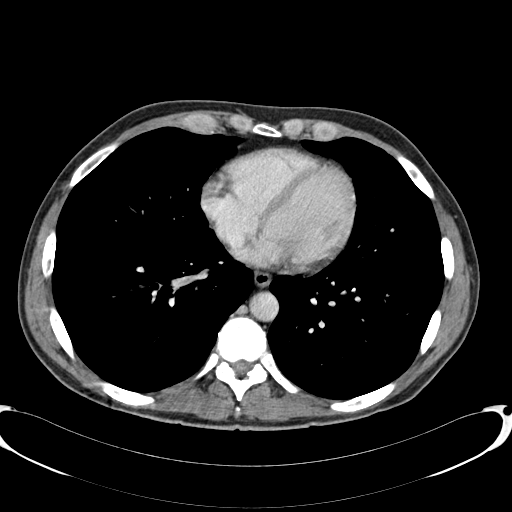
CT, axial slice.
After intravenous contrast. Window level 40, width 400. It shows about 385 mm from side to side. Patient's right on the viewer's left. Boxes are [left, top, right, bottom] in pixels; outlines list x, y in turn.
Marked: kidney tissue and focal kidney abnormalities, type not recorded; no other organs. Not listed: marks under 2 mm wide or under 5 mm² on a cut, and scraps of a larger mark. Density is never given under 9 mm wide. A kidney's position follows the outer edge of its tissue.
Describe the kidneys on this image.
No kidney is on this slice, which lies about 11 cm above the level of the kidneys.